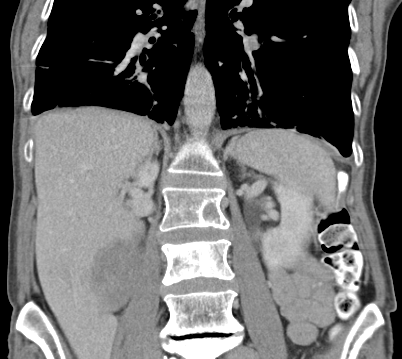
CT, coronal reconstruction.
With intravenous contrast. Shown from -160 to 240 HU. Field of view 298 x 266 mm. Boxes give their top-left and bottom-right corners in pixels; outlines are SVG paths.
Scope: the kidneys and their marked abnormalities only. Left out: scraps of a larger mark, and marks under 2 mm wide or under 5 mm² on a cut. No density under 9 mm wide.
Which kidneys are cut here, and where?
Right kidney tissue: x1=134 y1=160 x2=160 y2=190. Left kidney x1=260 y1=181 x2=315 y2=272.
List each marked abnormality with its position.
The left kidney shows no marked focal abnormality here.